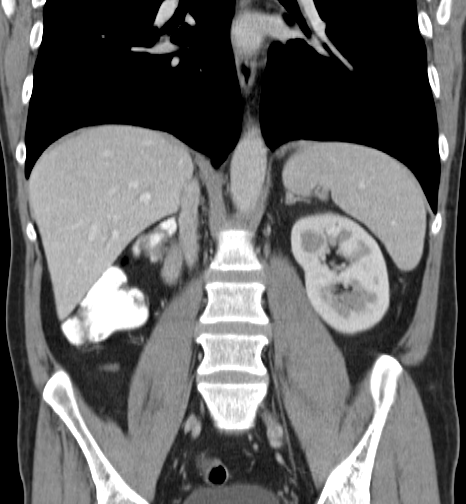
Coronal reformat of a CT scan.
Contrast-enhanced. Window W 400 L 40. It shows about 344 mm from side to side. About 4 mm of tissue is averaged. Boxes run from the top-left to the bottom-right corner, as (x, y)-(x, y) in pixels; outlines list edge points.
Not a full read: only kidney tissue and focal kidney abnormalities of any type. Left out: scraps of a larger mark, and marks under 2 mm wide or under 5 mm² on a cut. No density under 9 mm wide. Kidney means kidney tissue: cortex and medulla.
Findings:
There is no right kidney. Left kidney tissue: outline (320, 215) (331, 215) (349, 218) (369, 234) (377, 243) (381, 250) (385, 261) (385, 265) (387, 267) (389, 285) (389, 305) (383, 318) (373, 327) (367, 330) (352, 334) (337, 331) (321, 318) (313, 307) (309, 298) (306, 289) (304, 270) (297, 262) (292, 251) (291, 232) (293, 226) (302, 218) (316, 217).